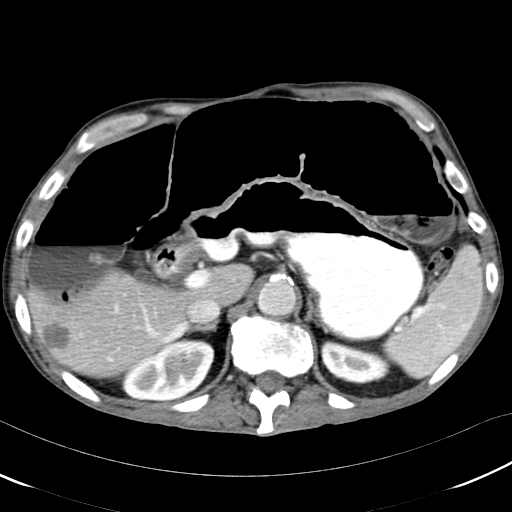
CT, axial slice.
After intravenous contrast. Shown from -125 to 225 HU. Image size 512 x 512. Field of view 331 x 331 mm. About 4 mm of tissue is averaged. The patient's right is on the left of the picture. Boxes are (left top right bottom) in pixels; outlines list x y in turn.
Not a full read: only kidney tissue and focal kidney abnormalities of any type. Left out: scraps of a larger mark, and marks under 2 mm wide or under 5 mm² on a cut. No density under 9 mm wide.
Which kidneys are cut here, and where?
Right kidney (123 341 216 402); the slice crosses its upper pole. The left renal parenchyma is at (321 342 388 383), at the level of its upper pole.
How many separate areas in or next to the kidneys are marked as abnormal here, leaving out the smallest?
None.
No focal abnormality is marked in either kidney on this image.